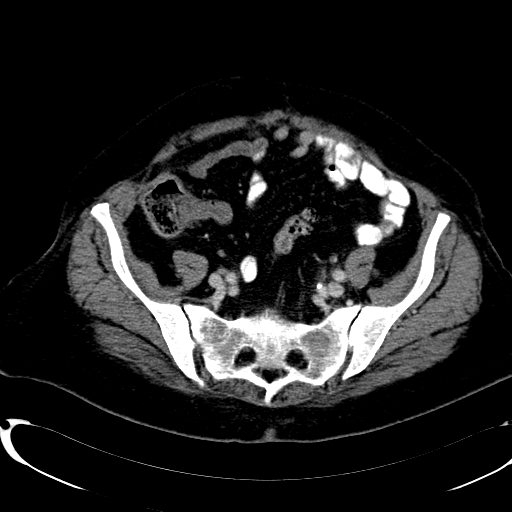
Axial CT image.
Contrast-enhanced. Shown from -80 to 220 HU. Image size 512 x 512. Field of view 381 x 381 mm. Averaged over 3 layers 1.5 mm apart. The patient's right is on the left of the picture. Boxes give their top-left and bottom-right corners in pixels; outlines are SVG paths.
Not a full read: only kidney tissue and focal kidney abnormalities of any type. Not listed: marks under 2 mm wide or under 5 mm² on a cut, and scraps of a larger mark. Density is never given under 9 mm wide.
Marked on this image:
This slice is roughly 7 cm below the level of the kidneys and shows no kidney.